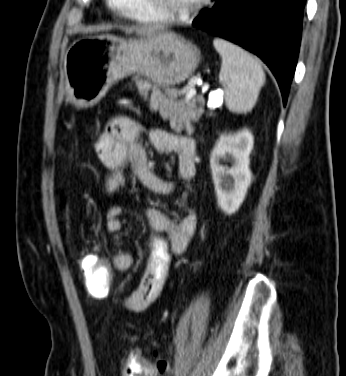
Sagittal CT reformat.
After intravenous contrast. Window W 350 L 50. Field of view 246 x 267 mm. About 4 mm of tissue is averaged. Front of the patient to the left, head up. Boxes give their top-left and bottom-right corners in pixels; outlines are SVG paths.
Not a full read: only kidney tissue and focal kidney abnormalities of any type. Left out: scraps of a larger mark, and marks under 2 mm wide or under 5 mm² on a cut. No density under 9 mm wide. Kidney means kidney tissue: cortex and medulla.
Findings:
The left renal parenchyma is at x1=208 y1=128 x2=255 y2=216.
No focal abnormality is marked in the left kidney on this image.